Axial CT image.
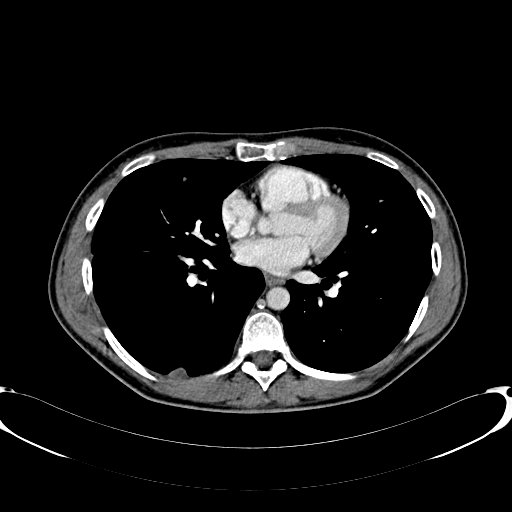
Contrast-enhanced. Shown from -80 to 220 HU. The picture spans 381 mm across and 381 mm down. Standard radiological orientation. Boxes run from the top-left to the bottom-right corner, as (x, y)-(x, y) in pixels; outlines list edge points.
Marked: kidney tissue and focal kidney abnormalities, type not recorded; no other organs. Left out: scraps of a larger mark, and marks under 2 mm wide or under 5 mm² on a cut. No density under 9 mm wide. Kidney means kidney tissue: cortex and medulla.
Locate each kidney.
No kidney is on this slice, which lies roughly 10 cm above the level of the kidneys.
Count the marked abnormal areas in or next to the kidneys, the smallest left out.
None.